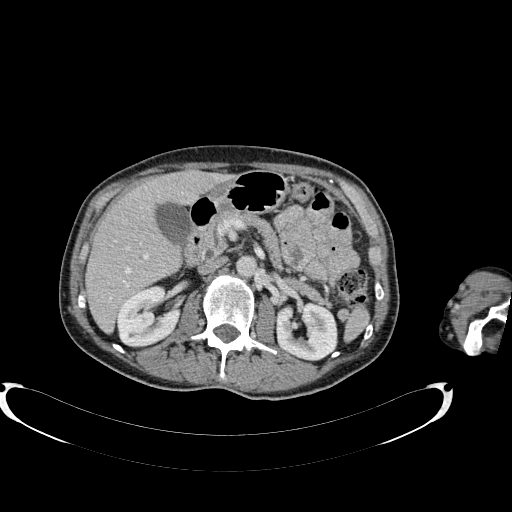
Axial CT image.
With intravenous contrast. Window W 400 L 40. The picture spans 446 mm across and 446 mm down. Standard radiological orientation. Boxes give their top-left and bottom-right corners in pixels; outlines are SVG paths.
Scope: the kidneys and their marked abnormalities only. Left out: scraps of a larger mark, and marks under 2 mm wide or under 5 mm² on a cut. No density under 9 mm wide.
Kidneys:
Right kidney tissue: x1=115 y1=285 x2=181 y2=349, cut through its interpolar region. Left kidney x1=274 y1=301 x2=339 y2=363, at the level of its interpolar region.
Right renal abnormality, at x1=128 y1=333 x2=134 y2=338; under 5 mm on this cut.
No focal abnormality is marked in the left kidney on this image.